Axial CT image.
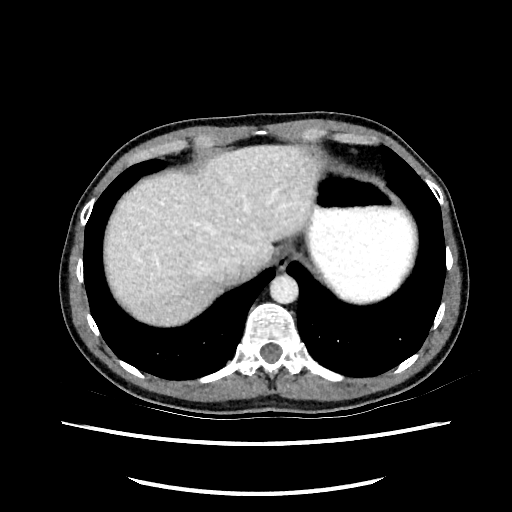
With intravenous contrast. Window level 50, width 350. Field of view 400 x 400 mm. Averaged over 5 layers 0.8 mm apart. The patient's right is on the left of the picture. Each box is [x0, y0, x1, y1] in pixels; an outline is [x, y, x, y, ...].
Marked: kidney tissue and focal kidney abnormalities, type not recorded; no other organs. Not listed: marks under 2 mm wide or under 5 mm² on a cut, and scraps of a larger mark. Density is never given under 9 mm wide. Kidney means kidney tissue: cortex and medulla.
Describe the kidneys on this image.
No kidney is on this slice, which lies about 4 cm above the level of the kidneys.